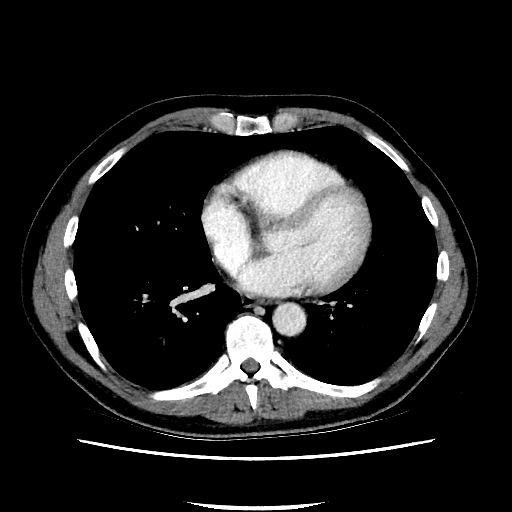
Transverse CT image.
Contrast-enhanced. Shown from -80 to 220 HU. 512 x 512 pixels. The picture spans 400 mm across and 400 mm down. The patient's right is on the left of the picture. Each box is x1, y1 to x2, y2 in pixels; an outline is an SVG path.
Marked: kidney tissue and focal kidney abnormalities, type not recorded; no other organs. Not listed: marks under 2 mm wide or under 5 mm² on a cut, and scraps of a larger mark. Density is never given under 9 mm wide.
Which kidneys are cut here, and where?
No kidney is on this slice, which lies roughly 9 cm above the level of the kidneys.
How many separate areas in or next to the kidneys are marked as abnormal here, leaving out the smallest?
None.